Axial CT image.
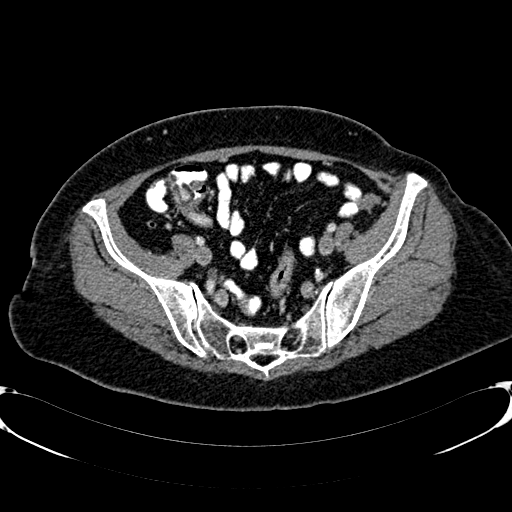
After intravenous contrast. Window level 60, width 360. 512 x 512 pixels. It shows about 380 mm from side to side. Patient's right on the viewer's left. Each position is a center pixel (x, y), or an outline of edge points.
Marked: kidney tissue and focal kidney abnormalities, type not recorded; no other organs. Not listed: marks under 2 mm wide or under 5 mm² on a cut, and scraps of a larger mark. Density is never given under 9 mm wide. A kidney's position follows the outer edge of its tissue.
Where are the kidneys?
No kidney is on this slice, which lies about 8 cm below the level of the kidney.
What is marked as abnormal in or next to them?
None.